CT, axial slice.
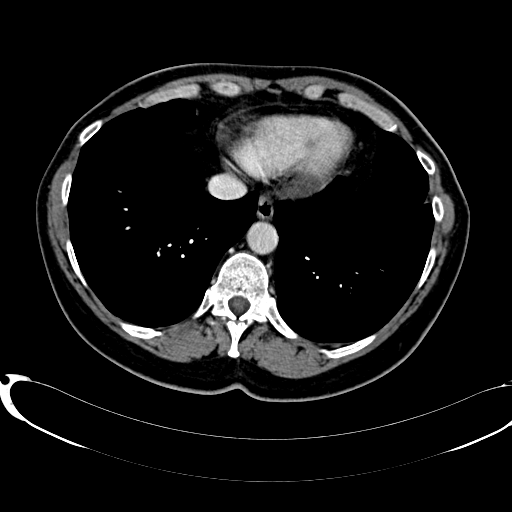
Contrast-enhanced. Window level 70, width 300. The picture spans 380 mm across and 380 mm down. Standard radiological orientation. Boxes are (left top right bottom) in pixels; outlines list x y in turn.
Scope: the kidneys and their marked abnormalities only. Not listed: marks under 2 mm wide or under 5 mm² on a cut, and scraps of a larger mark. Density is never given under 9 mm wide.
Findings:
The slice lies above the level of the kidneys, by about 7 cm; no kidney tissue is cut.